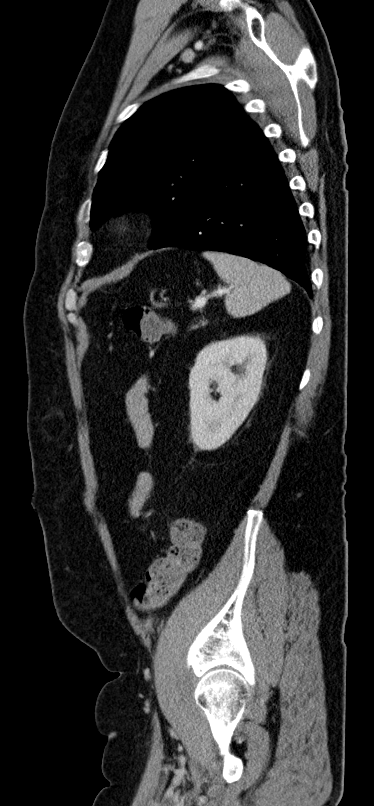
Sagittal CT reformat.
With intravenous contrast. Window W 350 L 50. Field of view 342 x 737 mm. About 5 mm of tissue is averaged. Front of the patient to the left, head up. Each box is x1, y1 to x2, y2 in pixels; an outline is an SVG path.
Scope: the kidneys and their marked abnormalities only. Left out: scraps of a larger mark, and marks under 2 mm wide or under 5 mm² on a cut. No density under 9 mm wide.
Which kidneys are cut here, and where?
Left kidney x1=187 y1=333 x2=269 y2=452.
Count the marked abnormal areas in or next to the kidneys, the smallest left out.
None.
The left kidney shows no marked focal lesion here.